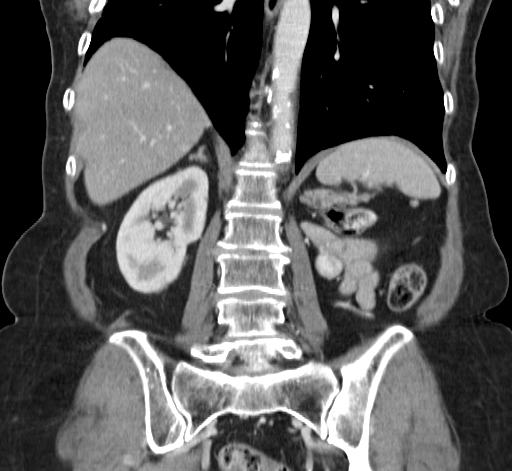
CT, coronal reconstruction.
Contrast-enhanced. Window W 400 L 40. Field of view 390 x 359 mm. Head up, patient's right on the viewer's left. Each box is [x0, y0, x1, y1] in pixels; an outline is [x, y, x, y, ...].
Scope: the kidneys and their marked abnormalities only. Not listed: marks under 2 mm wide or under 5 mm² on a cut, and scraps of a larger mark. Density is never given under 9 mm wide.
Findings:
Right kidney tissue: outline [193, 167, 202, 170, 206, 174, 208, 179, 206, 219, 201, 236, 196, 242, 192, 242, 186, 247, 184, 262, 182, 264, 179, 274, 173, 282, 159, 292, 141, 293, 129, 284, 119, 267, 116, 254, 118, 231, 127, 212, 133, 205, 135, 200, 145, 189, 153, 185, 155, 182]. The left renal fossa holds no kidney.
The right kidney shows no marked lesion here.